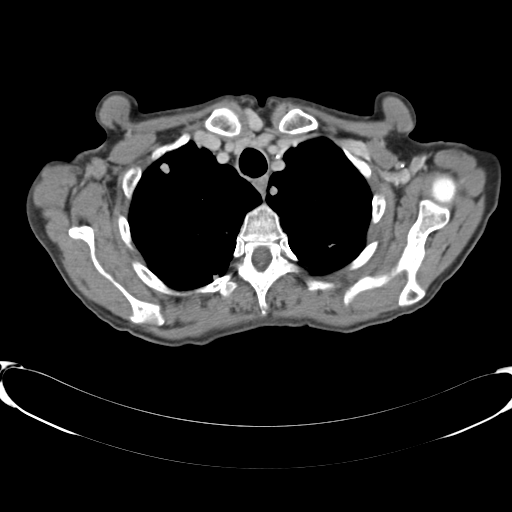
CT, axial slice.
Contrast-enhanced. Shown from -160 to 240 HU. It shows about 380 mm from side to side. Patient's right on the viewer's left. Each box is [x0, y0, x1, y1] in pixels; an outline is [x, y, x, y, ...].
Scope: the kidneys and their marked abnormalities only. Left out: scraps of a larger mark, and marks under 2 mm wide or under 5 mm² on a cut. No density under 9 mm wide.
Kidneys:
No kidney is on this slice, which lies about 20 cm above the level of the kidneys.